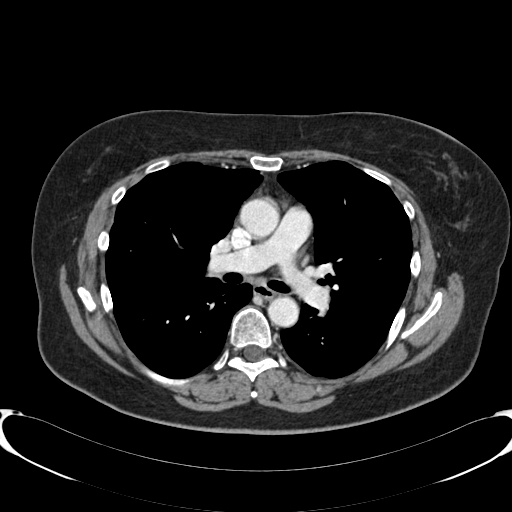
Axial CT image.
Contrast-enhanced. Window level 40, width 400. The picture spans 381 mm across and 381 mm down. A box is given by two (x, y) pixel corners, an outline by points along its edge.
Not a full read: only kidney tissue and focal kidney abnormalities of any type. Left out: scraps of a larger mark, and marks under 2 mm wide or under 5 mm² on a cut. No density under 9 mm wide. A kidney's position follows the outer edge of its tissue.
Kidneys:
No kidney is on this slice, which lies roughly 16 cm above the level of the kidneys.